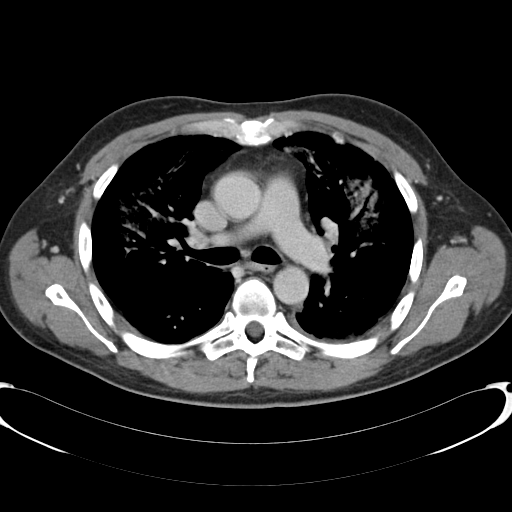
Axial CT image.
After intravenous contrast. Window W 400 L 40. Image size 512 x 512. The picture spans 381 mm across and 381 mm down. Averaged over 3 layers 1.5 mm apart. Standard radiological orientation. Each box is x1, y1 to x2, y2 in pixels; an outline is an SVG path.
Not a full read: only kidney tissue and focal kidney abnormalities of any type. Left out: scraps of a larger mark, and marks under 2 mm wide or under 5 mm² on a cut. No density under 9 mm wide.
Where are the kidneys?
This slice is about 15 cm above the level of the kidneys and shows no kidney.
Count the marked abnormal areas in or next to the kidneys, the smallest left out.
None.